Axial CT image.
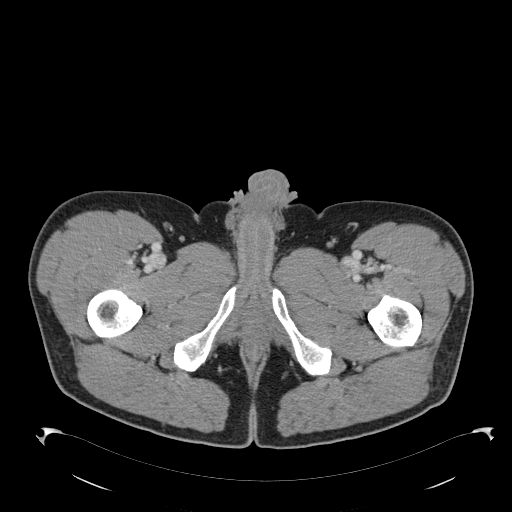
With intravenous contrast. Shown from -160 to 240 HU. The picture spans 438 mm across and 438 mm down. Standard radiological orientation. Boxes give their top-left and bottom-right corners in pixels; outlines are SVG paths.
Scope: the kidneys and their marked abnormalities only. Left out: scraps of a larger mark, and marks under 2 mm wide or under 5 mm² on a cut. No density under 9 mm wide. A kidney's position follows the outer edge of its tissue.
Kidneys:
This slice is roughly 22 cm below the level of the kidneys and shows no kidney.